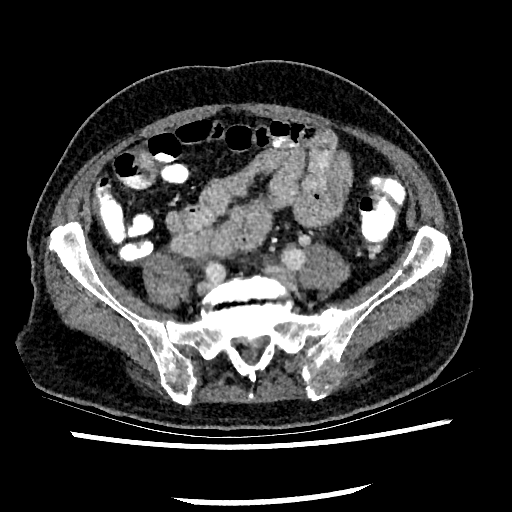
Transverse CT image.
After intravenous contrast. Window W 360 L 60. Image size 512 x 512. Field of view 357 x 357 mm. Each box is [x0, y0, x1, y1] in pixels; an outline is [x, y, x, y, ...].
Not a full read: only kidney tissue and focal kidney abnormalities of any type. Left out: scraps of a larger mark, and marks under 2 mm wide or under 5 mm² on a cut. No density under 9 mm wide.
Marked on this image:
No kidney is on this slice, which lies less than 3 cm below the level of the kidneys.